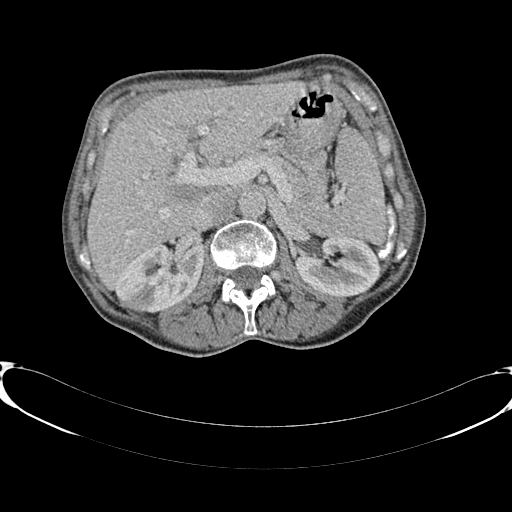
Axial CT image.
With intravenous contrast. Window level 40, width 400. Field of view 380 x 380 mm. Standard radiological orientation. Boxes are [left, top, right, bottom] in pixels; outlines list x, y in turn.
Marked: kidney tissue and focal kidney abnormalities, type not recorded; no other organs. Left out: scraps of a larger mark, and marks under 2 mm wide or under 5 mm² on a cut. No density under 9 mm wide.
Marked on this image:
Right kidney tissue: outline [187, 243, 192, 245, 201, 244, 205, 249, 205, 261, 203, 262, 203, 268, 197, 286, 195, 287, 193, 294, 185, 302, 181, 305, 176, 305, 171, 307, 170, 309, 158, 312, 138, 312, 132, 310, 135, 308, 143, 310, 151, 306, 155, 302, 155, 290, 149, 285, 142, 288, 130, 300, 119, 300, 117, 298, 117, 280, 119, 279, 121, 272, 124, 270, 124, 268, 135, 257, 143, 252, 149, 251, 154, 247, 166, 247, 172, 255, 170, 271, 172, 274, 176, 274, 177, 262, 175, 259, 177, 258, 179, 251, 184, 248]; the slice crosses its interpolar region. Left kidney tissue: outline [332, 237, 347, 237, 356, 239, 357, 241, 361, 241, 362, 243, 368, 245, 375, 252, 376, 258, 379, 261, 380, 265, 380, 276, 377, 282, 364, 294, 349, 296, 348, 298, 340, 298, 339, 296, 330, 296, 323, 294, 322, 292, 315, 290, 313, 287, 307, 284, 299, 275, 298, 269, 296, 268, 296, 259, 298, 257, 318, 257, 326, 264, 327, 267, 330, 267, 331, 264, 336, 263, 337, 261, 345, 258, 344, 254, 340, 252, 334, 252, 330, 255, 328, 253, 323, 252, 323, 243, 325, 242, 325, 240]; the slice crosses its interpolar region.
The right kidney has a focal lesion of 28 x 16 mm, posterolateral part, outline [147, 285, 152, 286, 155, 289, 154, 291, 155, 292, 155, 303, 152, 306, 144, 310, 140, 310, 135, 308, 125, 308, 119, 303, 120, 299, 129, 300, 137, 291]; about 65 HU inside, hypodense to the adjacent parenchyma (130 HU). The right kidney has a focal lesion of 8 x 5 mm, lateral part, at [145, 268, 157, 277].
The left kidney shows no marked focal lesion here.
Summary: two marked focal lesions, the largest 28 x 16 mm on the right.